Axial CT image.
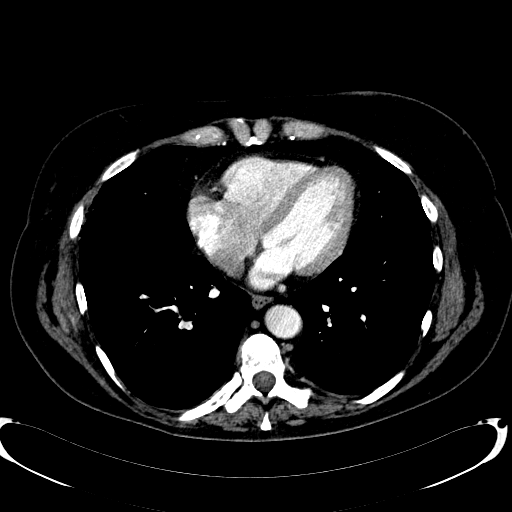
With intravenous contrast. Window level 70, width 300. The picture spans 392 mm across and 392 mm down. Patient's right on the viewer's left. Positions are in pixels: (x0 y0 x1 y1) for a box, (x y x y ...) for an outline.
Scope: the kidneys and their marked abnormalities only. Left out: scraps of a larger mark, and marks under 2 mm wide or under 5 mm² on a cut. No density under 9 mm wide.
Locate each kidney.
This slice is about 11 cm above the level of the kidneys and shows no kidney.
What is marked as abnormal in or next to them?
None.